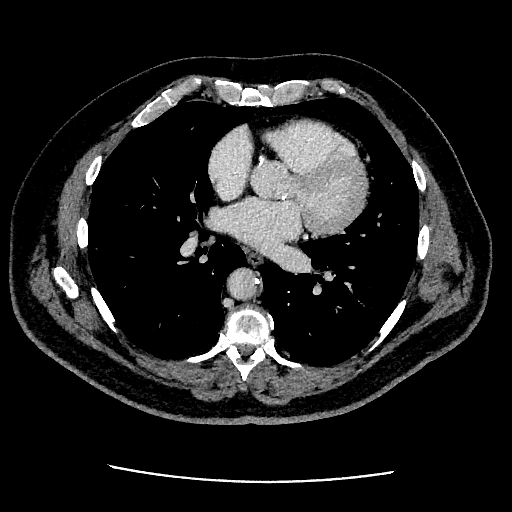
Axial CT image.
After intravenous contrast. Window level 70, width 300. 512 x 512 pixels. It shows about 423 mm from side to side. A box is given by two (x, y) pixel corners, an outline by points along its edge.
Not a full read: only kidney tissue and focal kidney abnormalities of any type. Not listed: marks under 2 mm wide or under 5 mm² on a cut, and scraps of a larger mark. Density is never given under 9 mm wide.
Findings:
The slice lies above the level of the kidneys, by about 12 cm; no kidney tissue is cut.